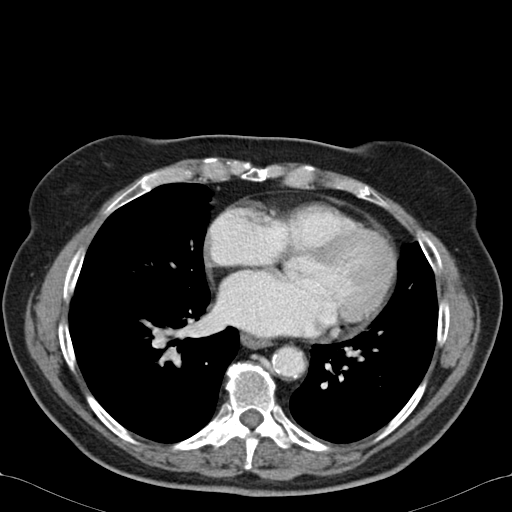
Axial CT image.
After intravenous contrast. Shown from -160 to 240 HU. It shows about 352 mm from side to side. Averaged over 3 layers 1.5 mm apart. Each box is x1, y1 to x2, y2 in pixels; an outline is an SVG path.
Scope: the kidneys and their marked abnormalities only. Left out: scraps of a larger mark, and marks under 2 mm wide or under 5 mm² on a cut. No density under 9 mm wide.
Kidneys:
This slice is roughly 10 cm above the level of the kidney and shows no kidney.